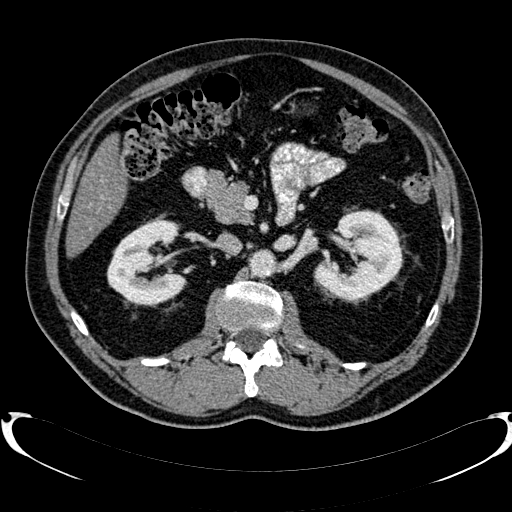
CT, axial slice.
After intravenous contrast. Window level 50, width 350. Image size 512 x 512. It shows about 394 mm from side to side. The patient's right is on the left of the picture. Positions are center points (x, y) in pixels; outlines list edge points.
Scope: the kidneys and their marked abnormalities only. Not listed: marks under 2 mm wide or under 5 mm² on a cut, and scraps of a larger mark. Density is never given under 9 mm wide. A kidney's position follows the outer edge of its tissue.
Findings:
Right kidney tissue: outline (162, 220) (174, 221) (180, 227) (178, 234) (169, 244) (165, 244) (162, 241) (156, 242) (149, 249) (149, 253) (154, 263) (150, 266) (150, 269) (147, 270) (149, 270) (148, 272) (138, 271) (136, 273) (139, 277) (143, 277) (150, 280) (159, 278) (166, 273) (179, 274) (182, 277) (185, 277) (186, 283) (178, 295) (173, 298) (170, 298) (166, 302) (158, 303) (151, 306) (139, 305) (123, 297) (109, 285) (107, 280) (108, 266) (118, 244) (126, 235) (143, 225); the slice crosses its mid portion. Left kidney tissue: outline (354, 212) (373, 212) (386, 220) (393, 228) (402, 252) (402, 261) (399, 271) (375, 292) (360, 299) (350, 299) (339, 296) (322, 284) (316, 276) (318, 269) (322, 266) (337, 270) (345, 275) (357, 273) (361, 262) (365, 259) (364, 256) (358, 248) (358, 241) (355, 238) (349, 239) (342, 233) (340, 235) (339, 231) (339, 219) (342, 223) (346, 215), cut through its mid portion.
No focal abnormality is marked in either kidney on this image.